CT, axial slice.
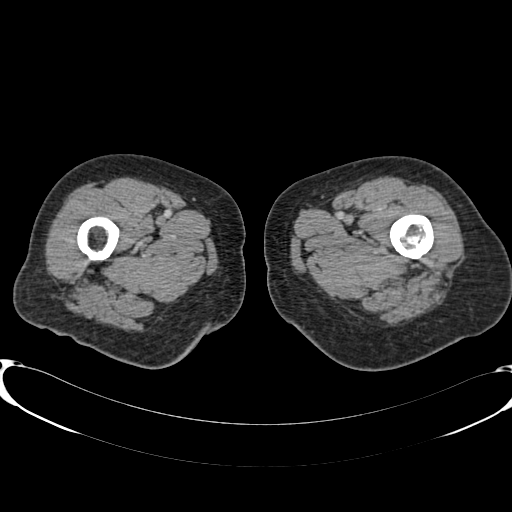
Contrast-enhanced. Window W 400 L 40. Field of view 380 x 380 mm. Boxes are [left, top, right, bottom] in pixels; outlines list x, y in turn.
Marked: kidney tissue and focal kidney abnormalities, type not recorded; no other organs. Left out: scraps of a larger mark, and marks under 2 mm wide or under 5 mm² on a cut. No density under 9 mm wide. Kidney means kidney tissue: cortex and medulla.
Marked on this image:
The slice lies below the level of the kidneys, by about 26 cm; no kidney tissue is cut.